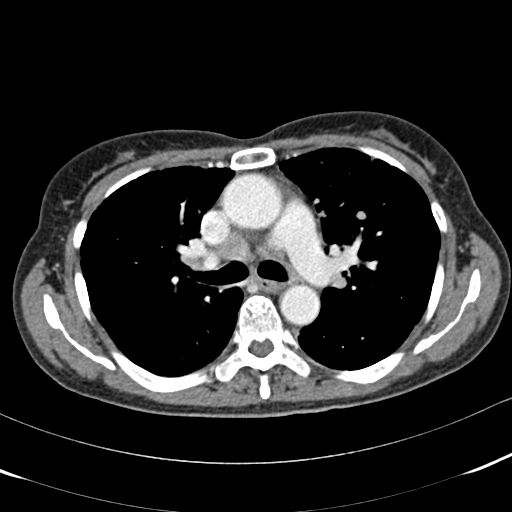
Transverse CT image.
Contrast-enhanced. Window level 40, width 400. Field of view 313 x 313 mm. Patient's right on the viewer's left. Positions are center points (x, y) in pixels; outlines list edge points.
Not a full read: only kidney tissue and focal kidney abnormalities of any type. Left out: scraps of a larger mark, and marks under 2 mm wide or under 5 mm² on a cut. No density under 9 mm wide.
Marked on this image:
This slice is about 13 cm above the level of the kidneys and shows no kidney.